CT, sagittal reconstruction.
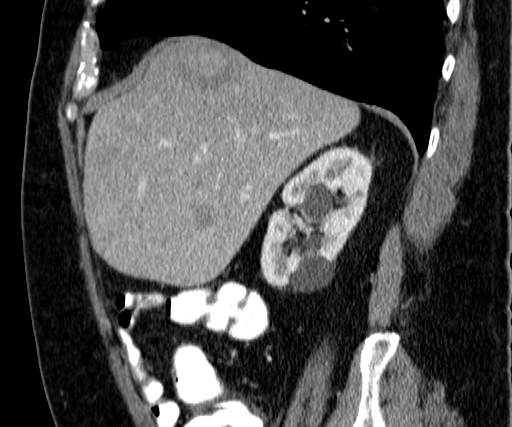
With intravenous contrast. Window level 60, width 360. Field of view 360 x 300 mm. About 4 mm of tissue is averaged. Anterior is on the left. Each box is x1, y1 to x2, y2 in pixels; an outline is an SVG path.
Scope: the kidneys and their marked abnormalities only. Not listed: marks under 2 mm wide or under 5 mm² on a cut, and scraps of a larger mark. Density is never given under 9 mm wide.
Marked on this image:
Right kidney tissue: outline M342 146L353 147L357 149L362 155L370 161L372 166L371 183L366 194V206L363 215L353 231L348 236L347 241L337 255L336 263L333 264L331 261L327 260L317 253L320 248L321 237L323 235V221L326 216L337 211L343 205L344 199L346 197L343 192L339 188L331 191L325 186L321 185L317 187L306 198L303 203L297 206L290 207L288 209V214L292 221V230L286 241L284 242L283 248L289 256L296 253L301 258L296 271L289 275V282L293 289L279 290L277 288H273L266 281L262 270L261 257L270 220L276 211L282 209L285 206L283 203L284 187L293 177L301 172L311 162L316 160L324 152L329 151L332 148Z.
| Finding | Site and notes | Size | Density | Location |
|---|---|---|---|---|
| focal lesion, right kidney | lower pole | 34 x 27 mm | mean about 10 HU, near water density, lower than the kidney tissue beside it (about 140 HU) | x1=288 y1=253 x2=335 y2=293 |
| focal lesion, right kidney | posterior part | 6 x 6 mm | - | x1=353 y1=189 x2=364 y2=198 |